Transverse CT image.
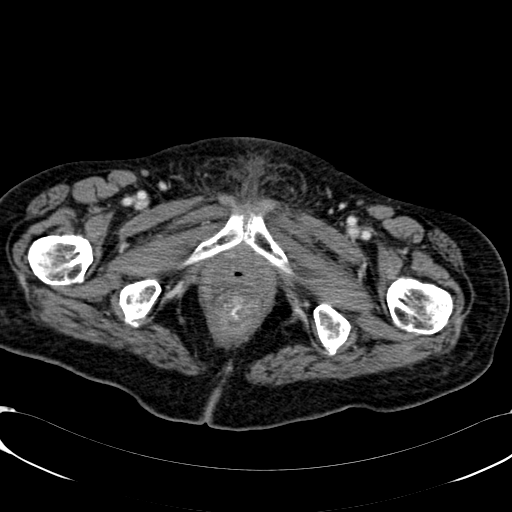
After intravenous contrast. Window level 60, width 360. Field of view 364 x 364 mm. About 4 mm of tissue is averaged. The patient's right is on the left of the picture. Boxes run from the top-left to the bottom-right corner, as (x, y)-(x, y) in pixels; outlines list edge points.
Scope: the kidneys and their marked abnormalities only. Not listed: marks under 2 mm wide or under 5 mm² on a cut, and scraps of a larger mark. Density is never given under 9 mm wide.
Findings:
This slice is about 19 cm below the level of the kidneys and shows no kidney.